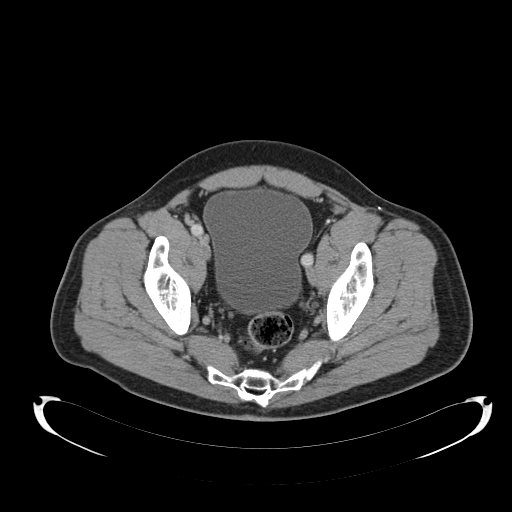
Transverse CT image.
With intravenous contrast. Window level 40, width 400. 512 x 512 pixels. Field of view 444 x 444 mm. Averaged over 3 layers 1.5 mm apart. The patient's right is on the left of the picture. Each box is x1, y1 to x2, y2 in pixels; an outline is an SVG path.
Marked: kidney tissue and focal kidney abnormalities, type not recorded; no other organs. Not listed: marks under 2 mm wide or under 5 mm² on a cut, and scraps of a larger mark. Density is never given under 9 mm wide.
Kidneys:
This slice is about 12 cm below the level of the kidneys and shows no kidney.